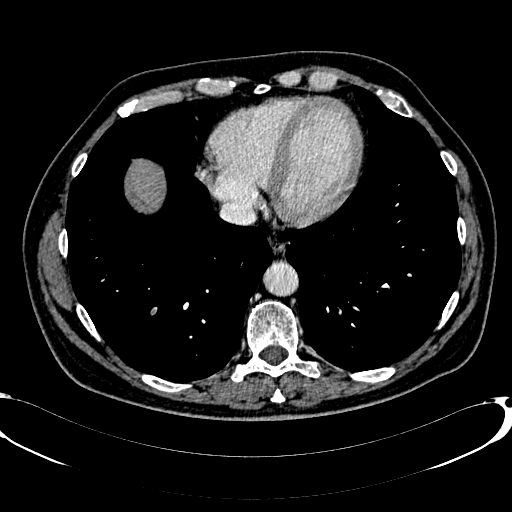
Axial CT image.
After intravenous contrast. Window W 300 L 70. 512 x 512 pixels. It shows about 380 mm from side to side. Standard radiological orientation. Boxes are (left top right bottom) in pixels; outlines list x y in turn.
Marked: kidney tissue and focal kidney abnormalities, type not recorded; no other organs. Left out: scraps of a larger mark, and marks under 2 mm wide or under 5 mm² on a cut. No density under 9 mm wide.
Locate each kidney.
This slice is roughly 4 cm above the level of the kidneys and shows no kidney.
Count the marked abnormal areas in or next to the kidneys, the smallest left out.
None.